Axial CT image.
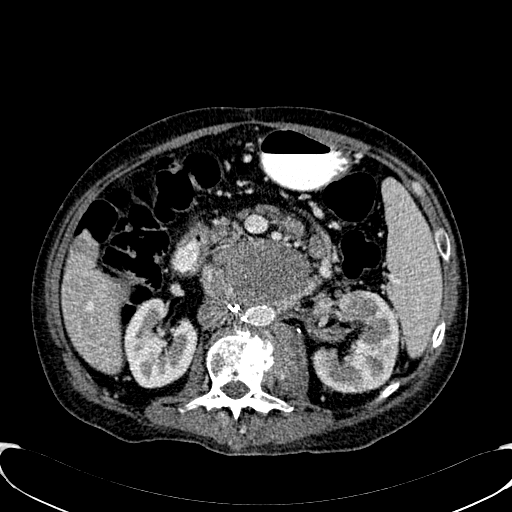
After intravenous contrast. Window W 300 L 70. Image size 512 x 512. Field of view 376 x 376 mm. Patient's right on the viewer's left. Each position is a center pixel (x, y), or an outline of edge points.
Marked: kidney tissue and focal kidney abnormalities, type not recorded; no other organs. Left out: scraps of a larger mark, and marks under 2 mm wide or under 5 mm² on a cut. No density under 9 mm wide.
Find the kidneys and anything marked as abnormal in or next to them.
Right kidney tissue: outline (154, 300) (163, 301) (163, 304) (166, 309) (166, 316) (153, 330) (153, 332) (155, 334) (164, 339) (163, 348) (166, 351) (172, 345) (173, 333) (181, 323) (187, 321) (197, 335) (197, 344) (195, 347) (194, 354) (188, 366) (180, 376) (164, 384) (162, 387) (148, 388) (143, 387) (136, 380) (131, 370) (126, 352) (126, 329) (132, 318) (136, 314) (140, 305); the slice crosses its interpolar region. Left kidney tissue: in two parts, outline (357, 291) (374, 293) (383, 300) (390, 308) (394, 314) (398, 327) (398, 349) (396, 351) (396, 361) (392, 372) (384, 383) (372, 389) (366, 389) (357, 392) (347, 392) (340, 391) (325, 383) (321, 379) (315, 365) (314, 356) (322, 350) (329, 353) (333, 349) (337, 349) (339, 353) (338, 361) (341, 365) (343, 362) (343, 358) (351, 353) (352, 345) (359, 339) (362, 334) (363, 327) (357, 320) (347, 316) (340, 309) (339, 304) (342, 298) (347, 293) and center (325, 305); the slice crosses its interpolar region.
No focal abnormality is marked in either kidney on this image.